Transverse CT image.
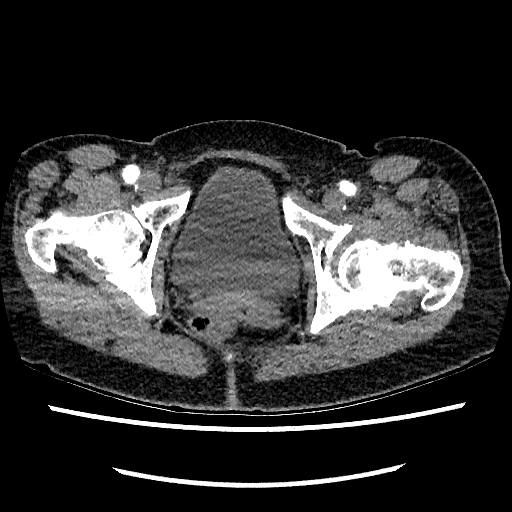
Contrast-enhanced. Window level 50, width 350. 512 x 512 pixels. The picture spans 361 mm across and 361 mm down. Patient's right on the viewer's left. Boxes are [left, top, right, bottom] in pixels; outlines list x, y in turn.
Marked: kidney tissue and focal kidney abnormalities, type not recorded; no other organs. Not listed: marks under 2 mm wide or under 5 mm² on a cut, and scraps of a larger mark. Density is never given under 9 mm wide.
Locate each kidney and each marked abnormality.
The slice lies below the level of the kidneys, by roughly 15 cm; no kidney tissue is cut.